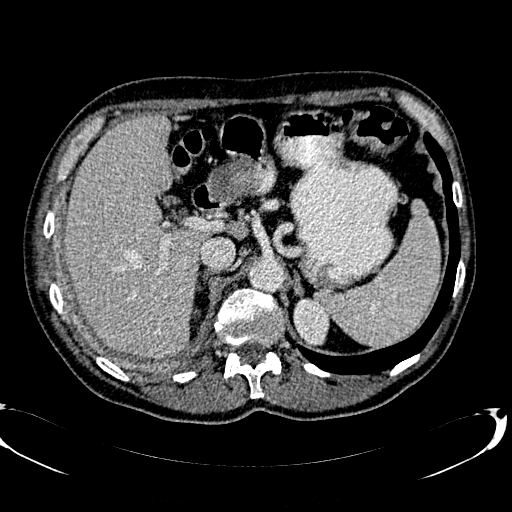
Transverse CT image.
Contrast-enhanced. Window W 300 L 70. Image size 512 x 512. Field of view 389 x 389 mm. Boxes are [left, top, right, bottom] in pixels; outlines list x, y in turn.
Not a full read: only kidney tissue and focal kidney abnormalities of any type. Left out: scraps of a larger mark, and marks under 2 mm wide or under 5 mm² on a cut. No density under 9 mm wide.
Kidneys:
No right kidney on this image. Left kidney tissue: [292, 297, 332, 348]; the slice crosses its upper pole.
No lesion is recorded in the left kidney on this cut.